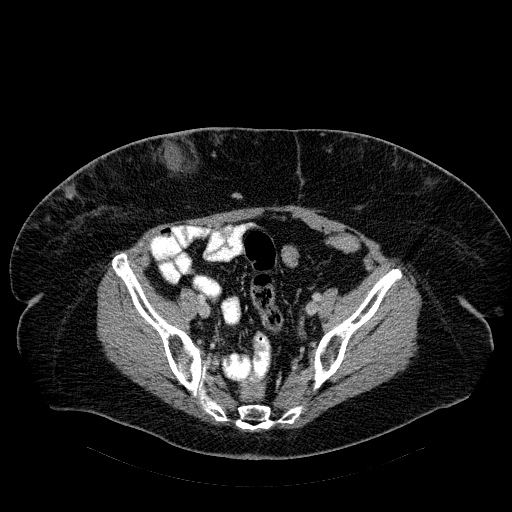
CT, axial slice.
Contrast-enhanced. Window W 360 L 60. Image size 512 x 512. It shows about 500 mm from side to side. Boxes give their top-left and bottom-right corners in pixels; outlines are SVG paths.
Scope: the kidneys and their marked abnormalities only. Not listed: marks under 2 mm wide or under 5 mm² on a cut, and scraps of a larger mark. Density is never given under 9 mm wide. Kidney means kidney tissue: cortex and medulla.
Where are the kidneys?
No kidney is on this slice, which lies about 13 cm below the level of the kidneys.
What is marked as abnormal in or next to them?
None.